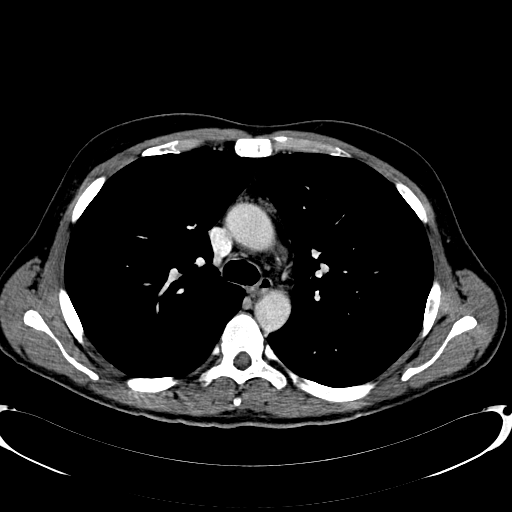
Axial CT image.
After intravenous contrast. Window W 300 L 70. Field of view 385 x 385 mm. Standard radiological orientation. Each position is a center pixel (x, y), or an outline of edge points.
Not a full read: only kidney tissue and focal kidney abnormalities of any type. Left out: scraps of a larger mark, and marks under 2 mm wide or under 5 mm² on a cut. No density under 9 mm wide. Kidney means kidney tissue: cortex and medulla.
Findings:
The slice lies above the level of the kidneys, by roughly 20 cm; no kidney tissue is cut.